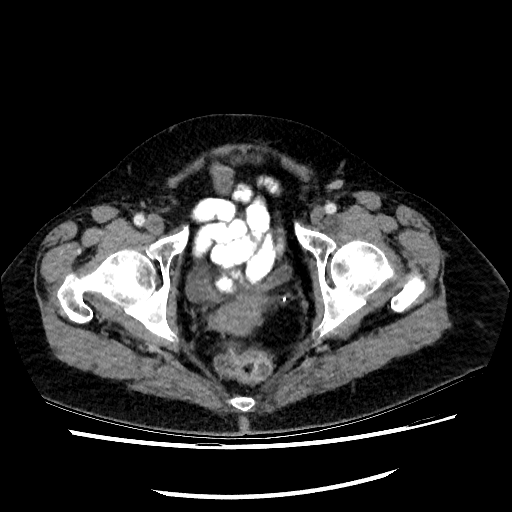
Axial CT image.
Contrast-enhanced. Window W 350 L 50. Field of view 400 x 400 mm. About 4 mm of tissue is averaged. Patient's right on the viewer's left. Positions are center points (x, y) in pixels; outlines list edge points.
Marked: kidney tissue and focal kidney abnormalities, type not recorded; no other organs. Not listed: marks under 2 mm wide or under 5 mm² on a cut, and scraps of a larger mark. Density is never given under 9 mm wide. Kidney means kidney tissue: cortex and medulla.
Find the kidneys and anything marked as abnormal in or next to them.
This slice is roughly 14 cm below the level of the kidneys and shows no kidney.